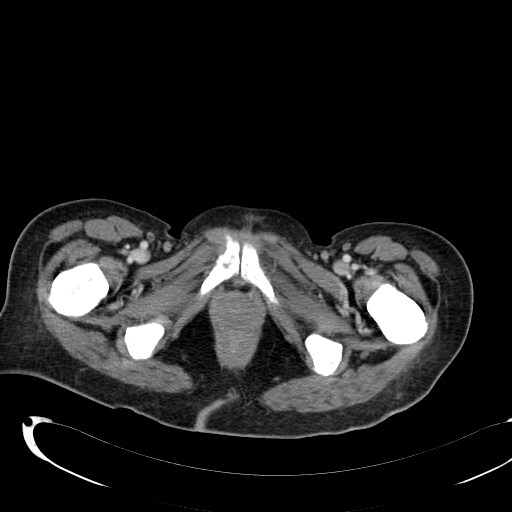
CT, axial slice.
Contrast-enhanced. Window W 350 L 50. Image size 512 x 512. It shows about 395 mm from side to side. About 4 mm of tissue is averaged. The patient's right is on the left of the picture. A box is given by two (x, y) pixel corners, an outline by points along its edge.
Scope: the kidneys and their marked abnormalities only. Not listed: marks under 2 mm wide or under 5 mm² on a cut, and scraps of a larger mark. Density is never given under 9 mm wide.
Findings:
No kidney is on this slice, which lies roughly 18 cm below the level of the kidneys.